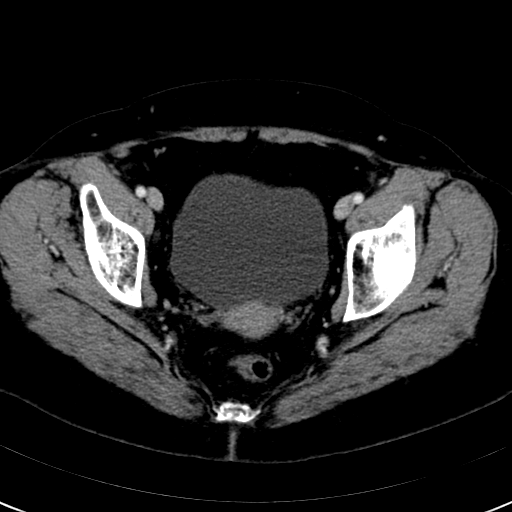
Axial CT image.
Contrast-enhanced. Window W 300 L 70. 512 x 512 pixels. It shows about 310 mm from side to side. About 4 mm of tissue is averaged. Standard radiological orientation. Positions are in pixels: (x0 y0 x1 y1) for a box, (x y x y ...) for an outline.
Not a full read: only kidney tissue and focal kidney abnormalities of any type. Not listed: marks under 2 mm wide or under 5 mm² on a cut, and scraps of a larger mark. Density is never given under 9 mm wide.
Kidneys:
This slice is about 17 cm below the level of the kidneys and shows no kidney.